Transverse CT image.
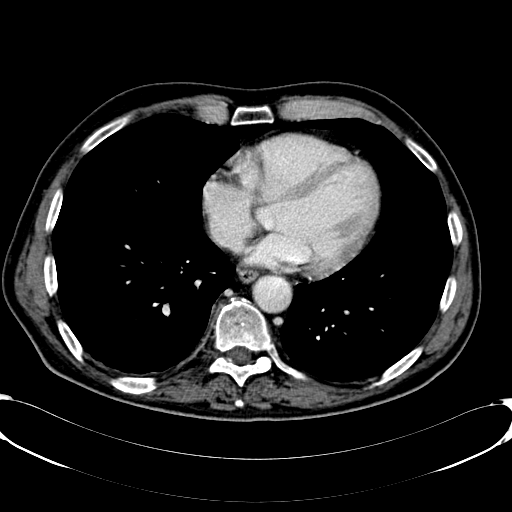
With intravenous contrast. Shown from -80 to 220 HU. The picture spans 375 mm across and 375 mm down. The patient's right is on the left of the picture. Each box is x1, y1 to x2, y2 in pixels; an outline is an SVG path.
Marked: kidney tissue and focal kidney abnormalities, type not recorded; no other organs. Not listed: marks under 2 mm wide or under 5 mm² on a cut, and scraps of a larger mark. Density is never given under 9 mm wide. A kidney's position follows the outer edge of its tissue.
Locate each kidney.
This slice is about 9 cm above the level of the kidneys and shows no kidney.
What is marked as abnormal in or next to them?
None.